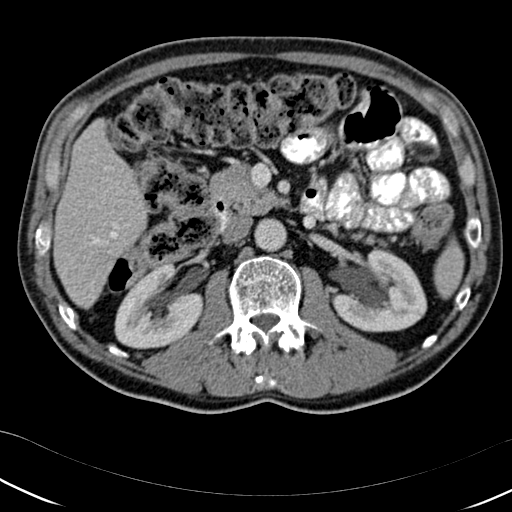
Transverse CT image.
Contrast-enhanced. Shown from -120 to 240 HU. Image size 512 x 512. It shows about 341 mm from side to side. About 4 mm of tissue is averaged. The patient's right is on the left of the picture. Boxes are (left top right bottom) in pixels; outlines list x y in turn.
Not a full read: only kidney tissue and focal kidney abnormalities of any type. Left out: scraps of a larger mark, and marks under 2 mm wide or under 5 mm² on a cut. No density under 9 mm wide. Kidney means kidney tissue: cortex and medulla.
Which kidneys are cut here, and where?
Right kidney (113 262 203 350), at the level of its interpolar region. The left renal parenchyma is at (330 249 429 333); the slice crosses its interpolar region.
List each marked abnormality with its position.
No focal abnormality is marked in either kidney on this image.